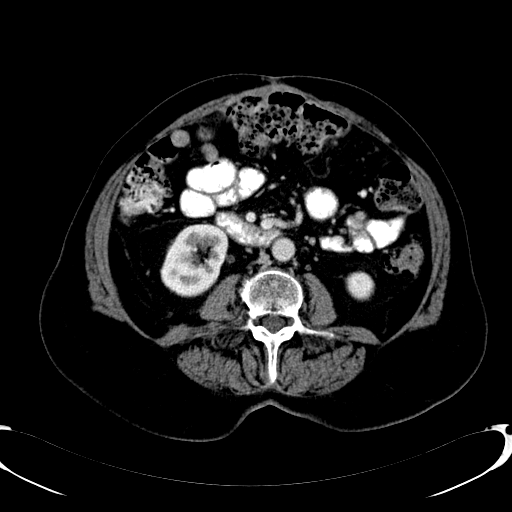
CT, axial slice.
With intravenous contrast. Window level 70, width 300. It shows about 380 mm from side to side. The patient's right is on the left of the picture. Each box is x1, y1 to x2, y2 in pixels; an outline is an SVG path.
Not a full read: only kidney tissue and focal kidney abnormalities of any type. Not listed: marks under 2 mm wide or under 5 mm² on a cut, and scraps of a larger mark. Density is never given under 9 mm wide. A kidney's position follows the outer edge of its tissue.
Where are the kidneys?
Right kidney tissue: outline M197 224H210L217 226L216 227L219 228L226 235L228 239V247L225 258L220 268L217 282H214L208 289L201 293L192 296H185L170 289L164 283L163 280H161V271L168 250L175 239L185 229Z. Left kidney tissue: outline M353 272H365L367 275L371 276L373 282L375 283V288L373 289L372 295L368 299L358 300L353 298L350 295V293L348 291V287L346 286V279Z, at the level of its lower pole.
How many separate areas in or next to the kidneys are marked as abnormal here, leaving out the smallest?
None.
No focal abnormality is marked in either kidney on this image.